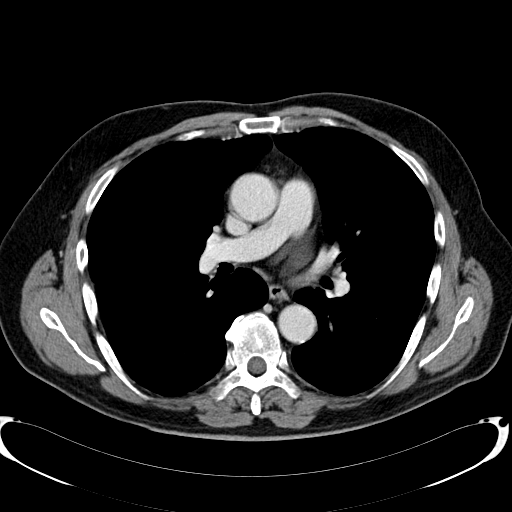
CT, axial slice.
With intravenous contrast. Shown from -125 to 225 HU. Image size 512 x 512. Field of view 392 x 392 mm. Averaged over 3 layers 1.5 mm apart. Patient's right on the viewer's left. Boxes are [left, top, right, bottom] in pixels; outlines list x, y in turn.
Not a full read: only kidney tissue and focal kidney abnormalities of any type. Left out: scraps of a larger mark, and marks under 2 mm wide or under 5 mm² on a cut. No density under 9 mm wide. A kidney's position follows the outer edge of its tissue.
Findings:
The slice lies above the level of the kidneys, by roughly 15 cm; no kidney tissue is cut.